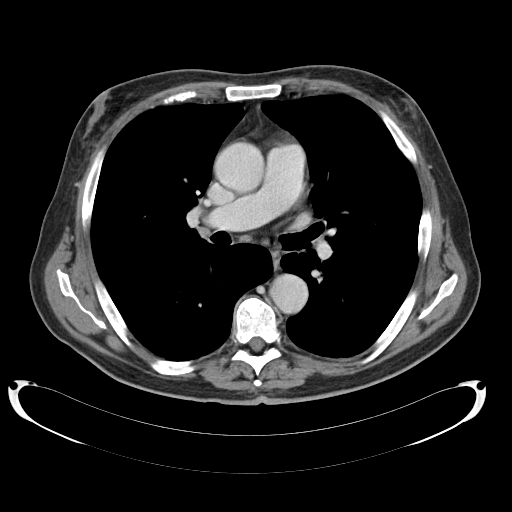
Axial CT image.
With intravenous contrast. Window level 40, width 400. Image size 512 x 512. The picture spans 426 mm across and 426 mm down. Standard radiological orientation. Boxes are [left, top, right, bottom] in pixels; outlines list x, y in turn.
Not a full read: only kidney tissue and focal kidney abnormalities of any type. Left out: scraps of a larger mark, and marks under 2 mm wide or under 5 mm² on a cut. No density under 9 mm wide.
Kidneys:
This slice is roughly 14 cm above the level of the kidneys and shows no kidney.